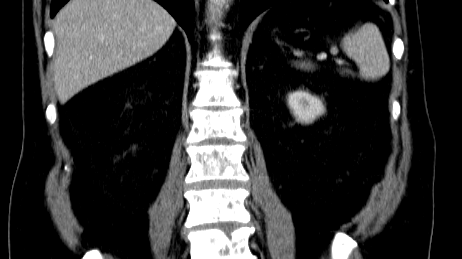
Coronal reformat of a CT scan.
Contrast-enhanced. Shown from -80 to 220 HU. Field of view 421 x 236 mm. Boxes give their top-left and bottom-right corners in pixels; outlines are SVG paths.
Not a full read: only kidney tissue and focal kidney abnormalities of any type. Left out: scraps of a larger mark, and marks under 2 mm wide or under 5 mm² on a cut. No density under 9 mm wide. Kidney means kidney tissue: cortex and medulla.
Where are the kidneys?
The right kidney is not seen on this cut. Left kidney tissue: x1=284 y1=88 x2=326 y2=124.
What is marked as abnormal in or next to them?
No focal abnormality is marked in the left kidney on this image.